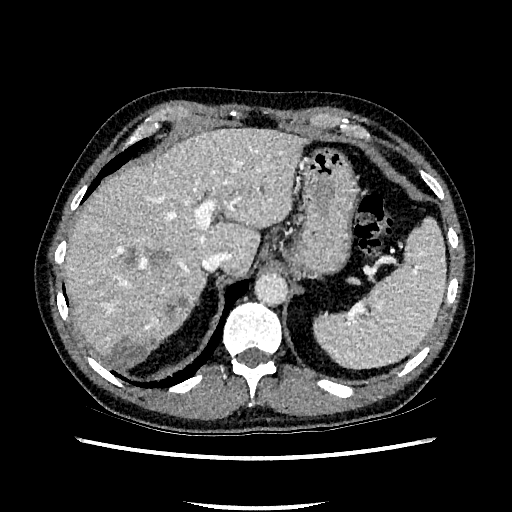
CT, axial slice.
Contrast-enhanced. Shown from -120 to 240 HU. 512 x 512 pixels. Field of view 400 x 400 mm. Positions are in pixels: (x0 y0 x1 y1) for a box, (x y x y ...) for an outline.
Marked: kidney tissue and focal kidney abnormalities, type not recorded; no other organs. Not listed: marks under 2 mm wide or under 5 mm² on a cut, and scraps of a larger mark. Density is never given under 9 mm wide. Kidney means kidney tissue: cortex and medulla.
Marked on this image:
The slice lies above the level of the kidneys, by about 3 cm; no kidney tissue is cut.